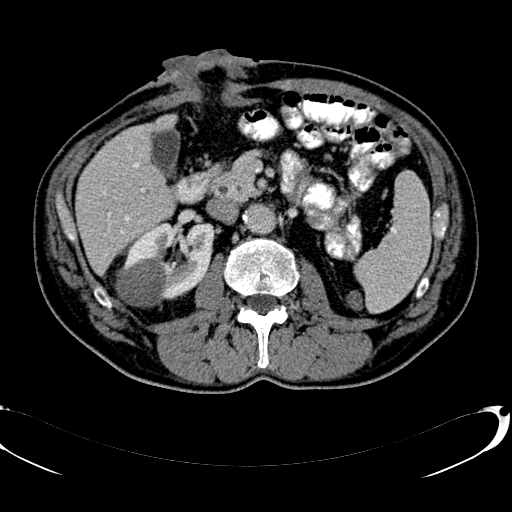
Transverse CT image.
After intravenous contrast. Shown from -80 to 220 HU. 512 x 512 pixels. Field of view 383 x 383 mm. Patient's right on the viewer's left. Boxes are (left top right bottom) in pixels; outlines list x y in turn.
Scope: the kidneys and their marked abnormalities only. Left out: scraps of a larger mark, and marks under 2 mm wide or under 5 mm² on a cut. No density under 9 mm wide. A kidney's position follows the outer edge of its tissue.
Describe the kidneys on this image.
Right kidney tissue: outline (163 223 168 223 173 229 180 230 180 233 183 235 184 238 187 236 187 234 194 226 200 225 201 223 210 223 214 227 215 231 213 253 211 254 210 263 207 267 205 275 193 289 185 291 184 293 177 295 174 298 162 298 166 280 161 263 158 260 146 260 132 269 123 270 123 267 126 265 128 253 130 252 132 245 148 231 162 225). The left kidney is not seen on this cut.
- Focal abnormality of the right kidney, posterolateral part, 40 mm, outline (149 259 156 259 161 262 166 279 162 297 157 303 150 306 132 305 124 301 120 297 116 289 115 279 117 273 122 270 131 269 139 265 143 261); mean about 40 HU, lower than the kidney tissue beside it (about 125 HU).